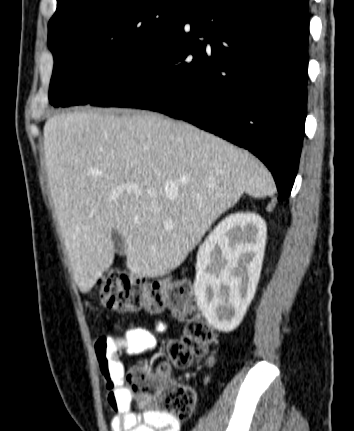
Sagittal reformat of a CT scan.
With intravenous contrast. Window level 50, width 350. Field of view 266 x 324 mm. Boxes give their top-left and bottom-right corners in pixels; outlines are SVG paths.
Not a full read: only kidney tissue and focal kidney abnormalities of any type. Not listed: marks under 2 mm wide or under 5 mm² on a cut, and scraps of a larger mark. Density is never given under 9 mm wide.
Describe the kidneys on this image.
Right kidney tissue: outline M231 213H256L260 215L261 218L267 224V235L264 257L262 260V267L260 270V277L258 280V284L255 288L253 299L246 310L244 319L232 331H219L206 319L200 311L196 301L195 285L197 276V255L200 246L207 235L224 220L225 216Z.
No focal abnormality is marked in the right kidney on this image.